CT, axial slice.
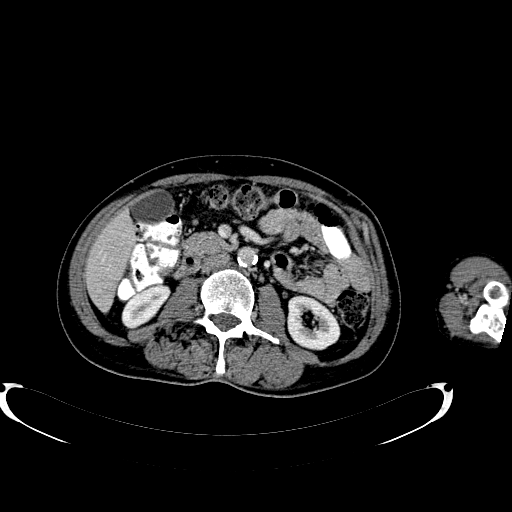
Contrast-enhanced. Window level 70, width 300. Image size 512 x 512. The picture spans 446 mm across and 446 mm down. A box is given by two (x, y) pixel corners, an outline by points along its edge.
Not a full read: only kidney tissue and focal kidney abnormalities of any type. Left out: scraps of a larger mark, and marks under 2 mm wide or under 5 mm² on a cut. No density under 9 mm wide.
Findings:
Right kidney (120, 284)-(172, 330), at the level of its lower third. Left kidney tissue: (286, 294)-(342, 352).
No abnormality is recorded in either kidney on this cut.